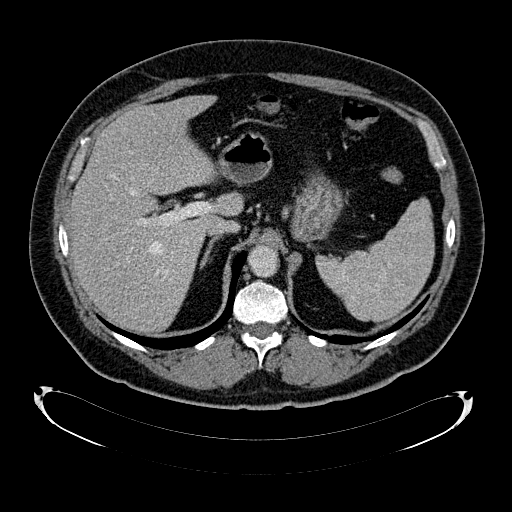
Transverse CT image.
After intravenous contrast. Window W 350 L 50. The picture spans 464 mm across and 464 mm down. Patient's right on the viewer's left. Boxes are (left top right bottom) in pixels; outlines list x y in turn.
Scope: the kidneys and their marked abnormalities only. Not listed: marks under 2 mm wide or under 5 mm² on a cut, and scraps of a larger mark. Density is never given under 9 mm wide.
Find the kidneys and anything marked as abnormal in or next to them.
This slice is less than 3 cm above the level of the kidneys and shows no kidney.